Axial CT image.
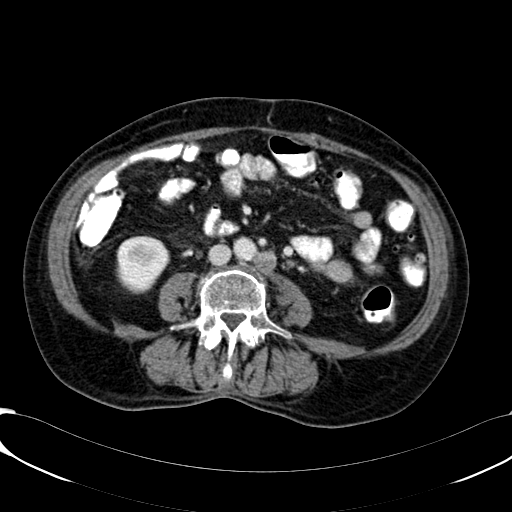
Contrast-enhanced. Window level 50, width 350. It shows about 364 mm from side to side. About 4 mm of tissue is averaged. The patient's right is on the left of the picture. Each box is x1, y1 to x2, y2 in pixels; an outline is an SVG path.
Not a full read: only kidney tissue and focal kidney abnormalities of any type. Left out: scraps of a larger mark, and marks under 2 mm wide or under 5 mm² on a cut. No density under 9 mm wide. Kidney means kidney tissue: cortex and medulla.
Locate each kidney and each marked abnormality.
Right kidney x1=116 y1=235 x2=170 y2=294, cut through its lower third. The left kidney is not seen on this cut.
The right kidney shows no marked lesion here.